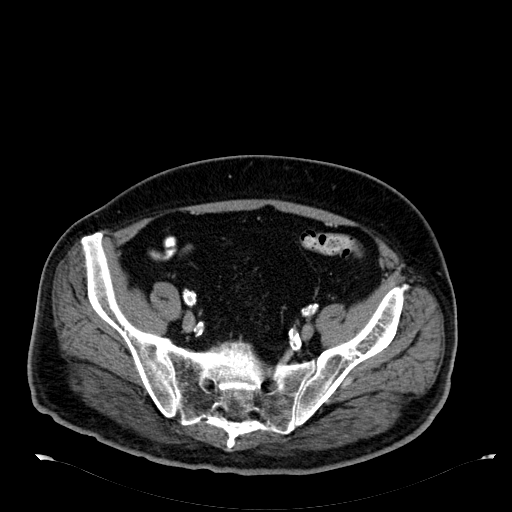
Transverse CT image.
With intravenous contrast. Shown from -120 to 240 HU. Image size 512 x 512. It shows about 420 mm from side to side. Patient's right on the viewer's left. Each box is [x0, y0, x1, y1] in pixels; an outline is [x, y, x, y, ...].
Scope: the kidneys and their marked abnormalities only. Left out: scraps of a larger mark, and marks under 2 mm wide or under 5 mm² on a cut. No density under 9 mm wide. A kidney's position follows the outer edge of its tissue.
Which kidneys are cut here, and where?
No kidney is on this slice, which lies roughly 12 cm below the level of the kidneys.
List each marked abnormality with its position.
None.